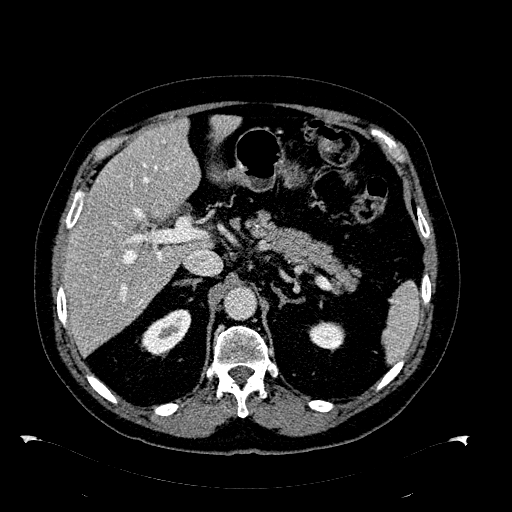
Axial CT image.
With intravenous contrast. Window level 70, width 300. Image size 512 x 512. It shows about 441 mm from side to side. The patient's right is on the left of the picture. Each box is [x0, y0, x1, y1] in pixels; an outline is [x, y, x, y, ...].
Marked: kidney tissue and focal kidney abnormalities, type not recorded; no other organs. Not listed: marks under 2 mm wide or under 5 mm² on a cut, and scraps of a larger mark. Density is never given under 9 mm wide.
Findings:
Right kidney [140, 308, 192, 356], at the level of its upper pole. Left kidney tissue: [306, 320, 347, 351]; the slice crosses its upper pole.
No focal abnormality is marked in either kidney on this image.